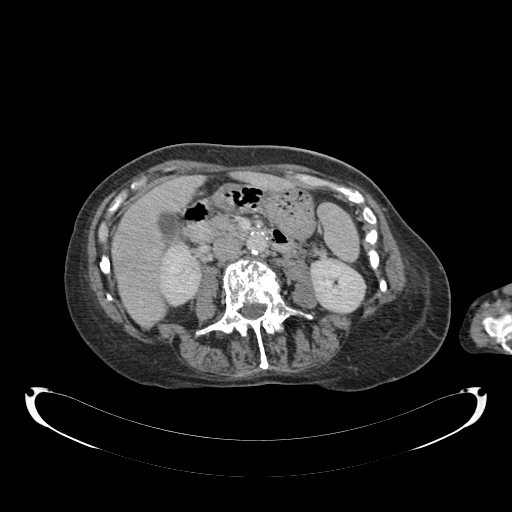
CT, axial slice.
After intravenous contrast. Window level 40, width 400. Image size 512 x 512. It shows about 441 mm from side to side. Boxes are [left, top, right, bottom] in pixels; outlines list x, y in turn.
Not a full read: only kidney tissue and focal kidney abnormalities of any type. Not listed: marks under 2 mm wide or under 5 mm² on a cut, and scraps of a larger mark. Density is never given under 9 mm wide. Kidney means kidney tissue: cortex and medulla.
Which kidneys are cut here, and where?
Right kidney tissue: [157, 241, 204, 308]. The left renal parenchyma is at [309, 255, 368, 315], at the level of its lower pole.
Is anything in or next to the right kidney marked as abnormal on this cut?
No. No focal abnormality is marked in the right kidney on this image.
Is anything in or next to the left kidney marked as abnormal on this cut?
No. No focal abnormality is marked in the left kidney on this image.